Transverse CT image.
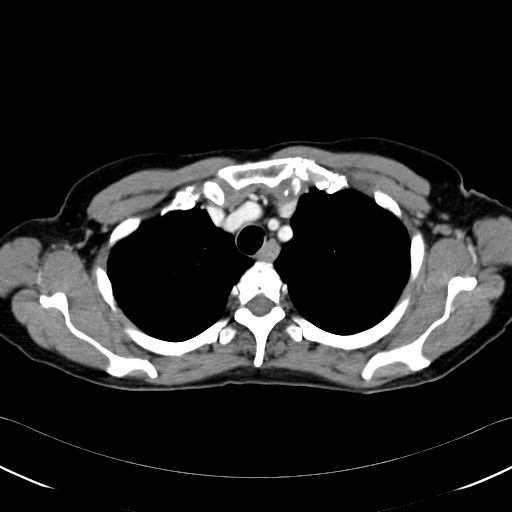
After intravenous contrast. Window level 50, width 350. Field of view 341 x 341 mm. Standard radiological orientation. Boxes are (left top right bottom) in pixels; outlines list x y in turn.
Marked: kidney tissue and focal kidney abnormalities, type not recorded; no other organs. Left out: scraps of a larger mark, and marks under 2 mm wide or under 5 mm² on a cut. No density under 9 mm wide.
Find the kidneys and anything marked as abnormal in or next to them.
No kidney is on this slice, which lies about 19 cm above the level of the kidneys.